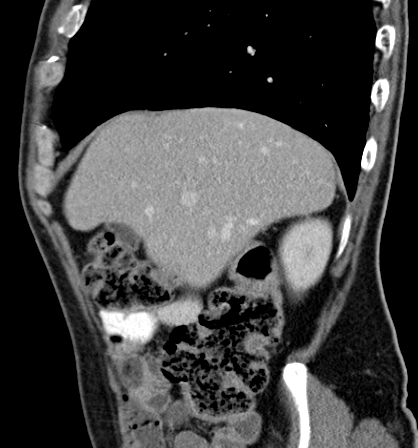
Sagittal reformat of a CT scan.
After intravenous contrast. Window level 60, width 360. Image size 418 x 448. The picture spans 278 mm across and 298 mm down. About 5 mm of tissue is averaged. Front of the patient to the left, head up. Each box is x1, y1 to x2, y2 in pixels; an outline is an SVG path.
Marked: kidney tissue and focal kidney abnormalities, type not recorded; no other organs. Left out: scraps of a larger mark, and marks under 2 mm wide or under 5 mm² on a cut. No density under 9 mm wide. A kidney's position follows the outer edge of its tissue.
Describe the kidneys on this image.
Right kidney tissue: outline M318 218L326 220L332 229L331 252L325 269L319 280L304 292L296 293L289 288L286 282V277L284 275L283 267L280 261L281 240L284 234L296 223L306 219Z.
No lesion is recorded in the right kidney on this cut.